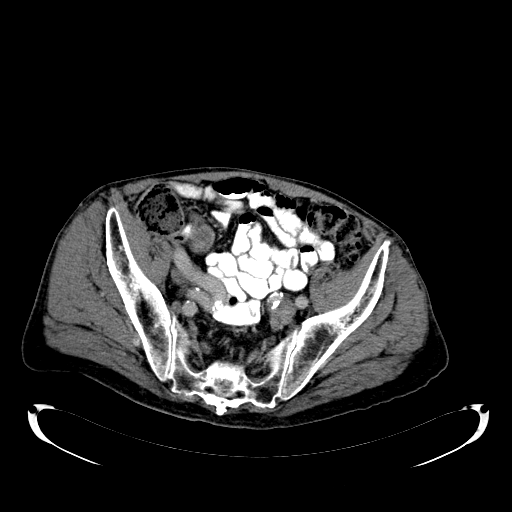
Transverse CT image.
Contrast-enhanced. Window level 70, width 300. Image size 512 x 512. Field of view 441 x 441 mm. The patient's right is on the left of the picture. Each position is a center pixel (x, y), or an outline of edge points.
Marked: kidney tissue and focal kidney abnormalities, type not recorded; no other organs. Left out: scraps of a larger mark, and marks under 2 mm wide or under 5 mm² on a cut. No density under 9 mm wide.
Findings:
No kidney is on this slice, which lies about 6 cm below the level of the kidneys.